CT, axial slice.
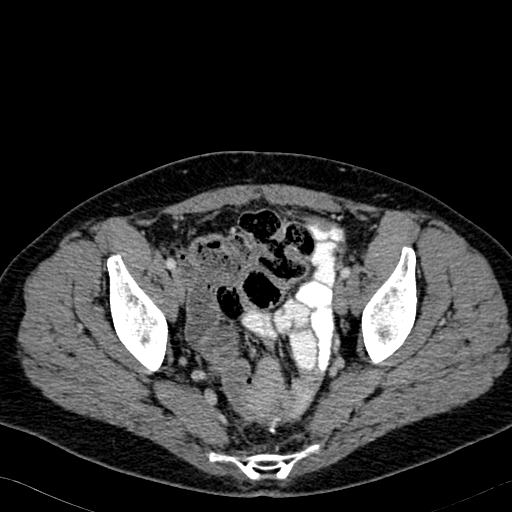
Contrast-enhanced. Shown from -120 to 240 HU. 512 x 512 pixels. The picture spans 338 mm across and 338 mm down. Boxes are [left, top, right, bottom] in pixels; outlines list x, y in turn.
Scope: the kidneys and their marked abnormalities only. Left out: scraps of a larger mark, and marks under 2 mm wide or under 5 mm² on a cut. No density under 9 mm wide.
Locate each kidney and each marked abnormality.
The slice lies below the level of the kidneys, by about 12 cm; no kidney tissue is cut.